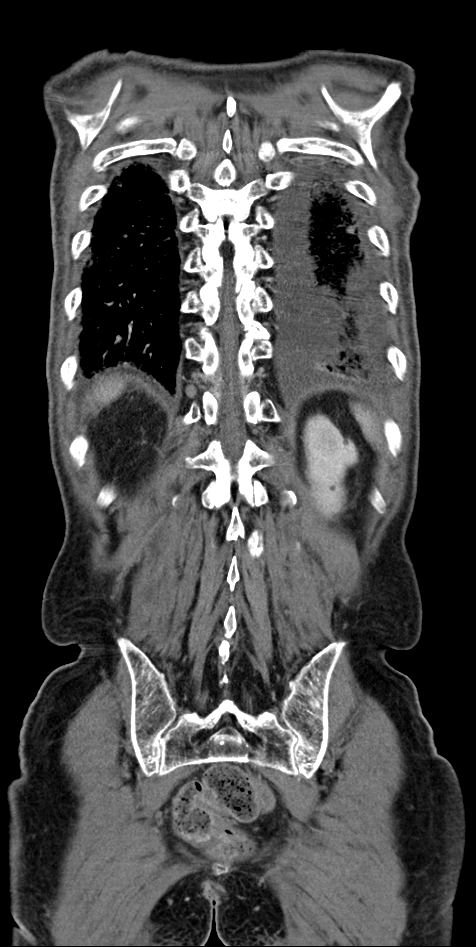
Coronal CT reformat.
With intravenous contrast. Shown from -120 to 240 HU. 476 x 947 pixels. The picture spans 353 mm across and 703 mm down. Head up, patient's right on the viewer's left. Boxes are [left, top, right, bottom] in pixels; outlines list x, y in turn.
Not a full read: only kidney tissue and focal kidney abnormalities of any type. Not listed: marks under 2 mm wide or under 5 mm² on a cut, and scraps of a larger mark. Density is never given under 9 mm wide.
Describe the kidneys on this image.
The right kidney is not seen on this cut. Left kidney tissue: [302, 412, 361, 519].
| Finding | Site and notes | Size | Density | Location |
|---|---|---|---|---|
| lesion, left kidney | smaller than 5 mm in this plane | - | - | [328, 486, 336, 492] |
| lesion, left kidney | under 5 mm on this cut | - | - | [342, 439, 350, 446] |